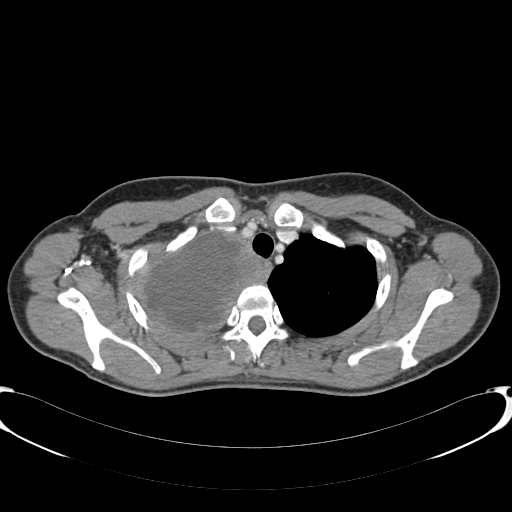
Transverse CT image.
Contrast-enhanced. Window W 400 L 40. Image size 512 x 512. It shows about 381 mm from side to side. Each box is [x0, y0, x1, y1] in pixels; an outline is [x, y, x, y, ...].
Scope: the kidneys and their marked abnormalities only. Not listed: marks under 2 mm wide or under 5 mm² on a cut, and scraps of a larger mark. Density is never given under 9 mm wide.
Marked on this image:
This slice is roughly 22 cm above the level of the kidneys and shows no kidney.